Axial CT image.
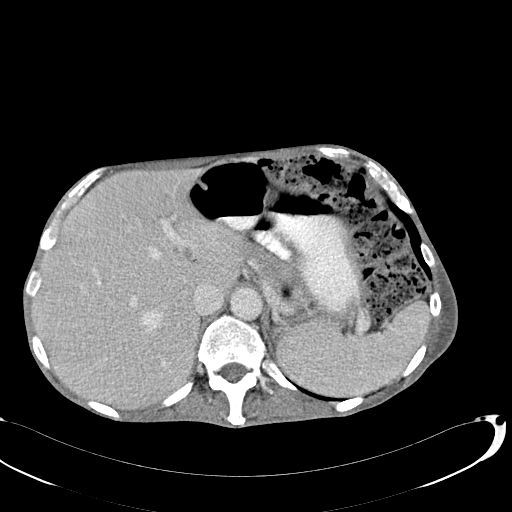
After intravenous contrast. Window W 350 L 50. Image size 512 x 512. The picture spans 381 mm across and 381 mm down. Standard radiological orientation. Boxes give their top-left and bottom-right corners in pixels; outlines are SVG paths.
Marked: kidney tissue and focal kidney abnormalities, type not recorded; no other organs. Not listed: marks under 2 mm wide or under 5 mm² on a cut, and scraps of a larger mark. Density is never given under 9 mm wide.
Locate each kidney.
The slice lies above the level of the kidney, by about 5 cm; no kidney tissue is cut.
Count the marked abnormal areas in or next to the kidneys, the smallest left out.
None.